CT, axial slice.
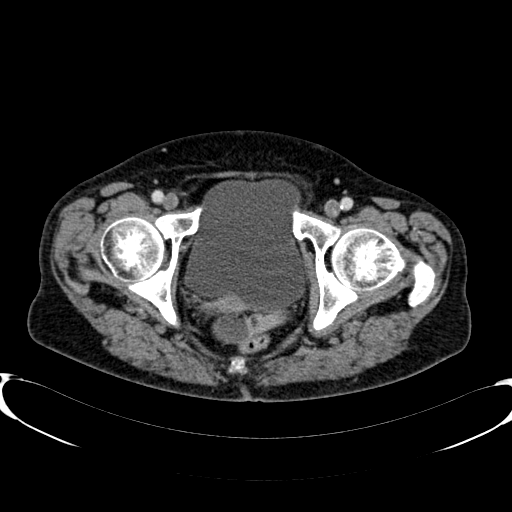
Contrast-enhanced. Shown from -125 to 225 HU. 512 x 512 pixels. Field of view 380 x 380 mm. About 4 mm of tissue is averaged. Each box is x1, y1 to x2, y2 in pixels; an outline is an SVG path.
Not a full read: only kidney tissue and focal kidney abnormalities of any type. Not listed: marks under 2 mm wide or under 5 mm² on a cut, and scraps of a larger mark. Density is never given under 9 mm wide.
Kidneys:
The slice lies below the level of the kidney, by roughly 13 cm; no kidney tissue is cut.